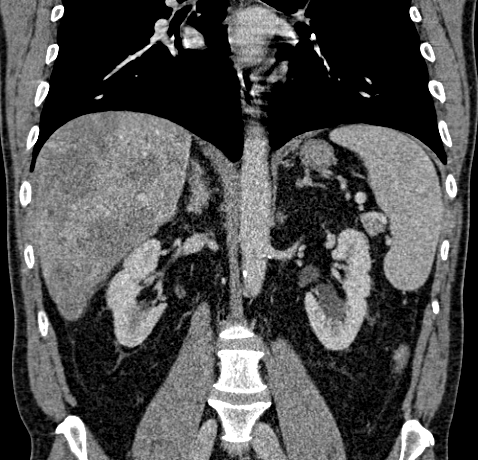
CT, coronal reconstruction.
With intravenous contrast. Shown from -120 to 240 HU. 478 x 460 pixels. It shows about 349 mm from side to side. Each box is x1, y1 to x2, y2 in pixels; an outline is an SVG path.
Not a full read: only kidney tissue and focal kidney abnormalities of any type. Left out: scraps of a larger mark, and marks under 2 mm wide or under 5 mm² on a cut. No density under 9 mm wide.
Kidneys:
Right kidney tissue: outline M148 240H157L160 243L159 257L157 259L155 270L148 277L143 278L140 282L141 289L135 298V302L142 311L150 309L161 303L167 304V307L160 316L159 321L156 323L155 327L144 342L137 347L129 348L120 344L116 338L114 328V314L108 307L107 290L112 278L122 269L123 262L126 258L135 248Z. Left kidney tissue: outline M345 229L357 230L363 236L367 243L368 252L371 258V290L367 298L368 312L356 337L349 347L345 350L331 351L323 345V343L319 340V338L312 329L307 310L305 308V297L309 292L317 294L318 303L321 306V308L326 311L328 317L331 319H340L345 314L346 310L344 304L346 302V295L342 287V281L345 278V269L349 264L346 261H339L333 257V252L338 246L339 233Z.
Area marked in the left renal sinus, at x1=317 y1=283 x2=337 y2=304; possibly part of the collecting system rather than a lesion; about 10 HU inside, near water density, lower than the kidney tissue beside it (about 115 HU).
No focal abnormality is marked in the right kidney on this image.